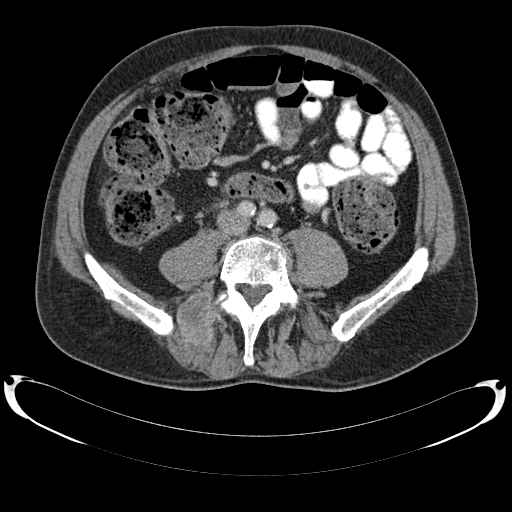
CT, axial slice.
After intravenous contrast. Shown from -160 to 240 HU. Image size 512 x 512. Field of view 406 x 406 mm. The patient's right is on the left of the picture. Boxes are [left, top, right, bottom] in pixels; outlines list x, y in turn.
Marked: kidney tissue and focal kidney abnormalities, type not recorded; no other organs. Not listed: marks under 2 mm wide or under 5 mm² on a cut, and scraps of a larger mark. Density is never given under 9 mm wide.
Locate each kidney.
The slice lies below the level of the kidneys, by less than 3 cm; no kidney tissue is cut.
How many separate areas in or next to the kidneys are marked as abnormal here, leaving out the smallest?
None.